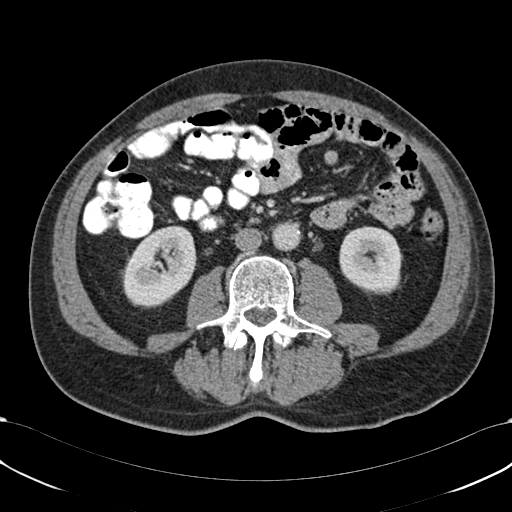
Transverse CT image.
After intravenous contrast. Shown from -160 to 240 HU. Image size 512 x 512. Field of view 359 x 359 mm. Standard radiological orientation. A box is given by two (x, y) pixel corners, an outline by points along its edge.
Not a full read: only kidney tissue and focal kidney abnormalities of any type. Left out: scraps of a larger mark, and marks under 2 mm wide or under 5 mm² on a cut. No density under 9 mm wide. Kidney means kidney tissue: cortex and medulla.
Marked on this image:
The right renal parenchyma is at (122, 225)-(197, 309). Left kidney (337, 225)-(403, 296), cut through its lower pole.
No focal abnormality is marked in either kidney on this image.